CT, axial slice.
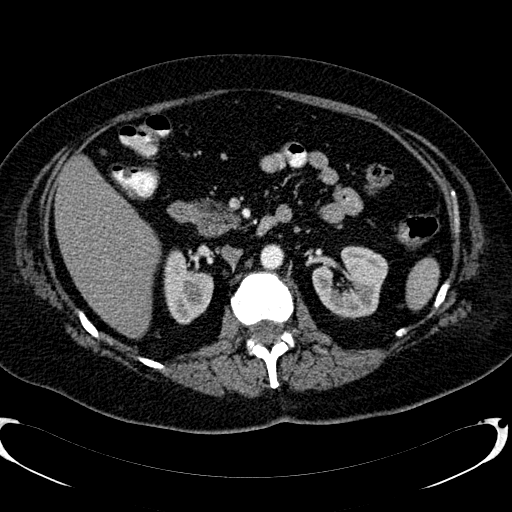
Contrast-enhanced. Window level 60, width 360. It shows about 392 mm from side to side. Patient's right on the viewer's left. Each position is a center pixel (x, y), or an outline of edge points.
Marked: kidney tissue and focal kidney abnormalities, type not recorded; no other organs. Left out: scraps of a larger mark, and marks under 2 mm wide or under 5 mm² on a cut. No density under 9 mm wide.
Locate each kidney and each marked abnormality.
Right kidney tissue: outline (174, 250) (181, 251) (185, 255) (187, 267) (190, 272) (194, 274) (203, 273) (209, 275) (211, 276) (213, 281) (213, 293) (207, 309) (188, 324) (181, 324) (175, 321) (171, 316) (166, 303) (164, 272) (168, 256). Left kidney tissue: outline (346, 248) (368, 249) (381, 255) (387, 263) (388, 273) (381, 286) (378, 298) (378, 306) (373, 314) (362, 317) (345, 317) (339, 315) (324, 305) (315, 289) (312, 275) (318, 268) (329, 269) (333, 275) (332, 283) (339, 290) (346, 292) (353, 288) (351, 281) (352, 275) (345, 267) (342, 261) (342, 252).
No focal abnormality is marked in either kidney on this image.